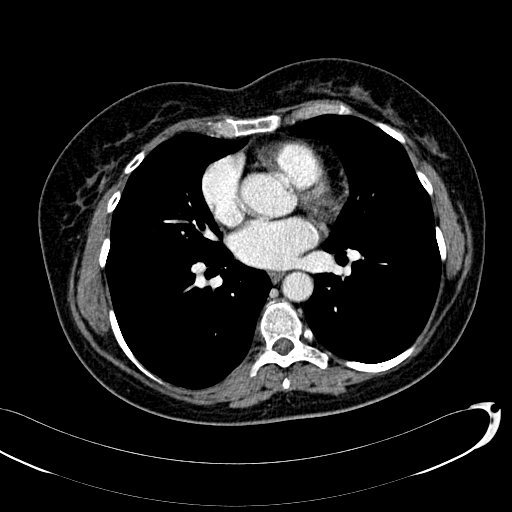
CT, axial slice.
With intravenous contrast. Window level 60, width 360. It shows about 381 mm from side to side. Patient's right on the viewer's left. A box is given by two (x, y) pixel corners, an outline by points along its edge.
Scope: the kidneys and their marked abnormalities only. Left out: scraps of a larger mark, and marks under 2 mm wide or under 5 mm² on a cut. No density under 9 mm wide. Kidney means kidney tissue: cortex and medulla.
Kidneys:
This slice is roughly 13 cm above the level of the kidneys and shows no kidney.